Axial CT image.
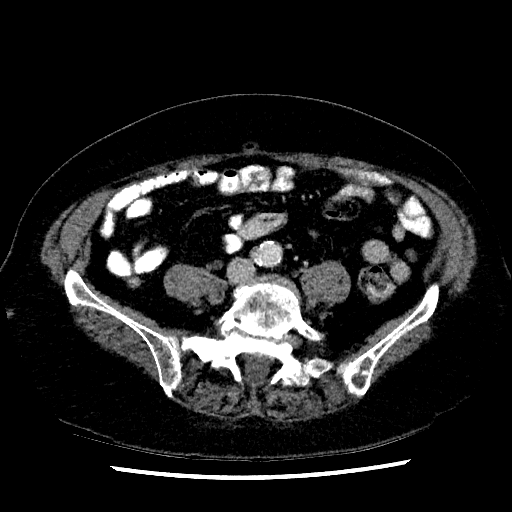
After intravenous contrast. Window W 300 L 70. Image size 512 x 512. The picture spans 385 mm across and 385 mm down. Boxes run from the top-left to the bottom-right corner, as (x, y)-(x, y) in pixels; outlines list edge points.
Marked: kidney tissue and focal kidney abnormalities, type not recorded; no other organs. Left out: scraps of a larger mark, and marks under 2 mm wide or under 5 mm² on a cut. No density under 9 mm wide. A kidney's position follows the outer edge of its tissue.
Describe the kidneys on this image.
This slice is roughly 5 cm below the level of the kidneys and shows no kidney.